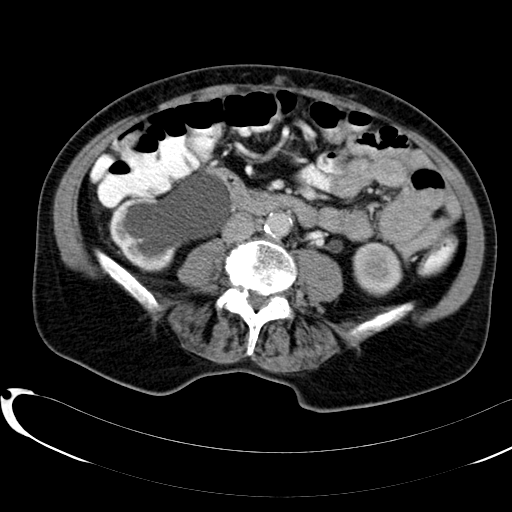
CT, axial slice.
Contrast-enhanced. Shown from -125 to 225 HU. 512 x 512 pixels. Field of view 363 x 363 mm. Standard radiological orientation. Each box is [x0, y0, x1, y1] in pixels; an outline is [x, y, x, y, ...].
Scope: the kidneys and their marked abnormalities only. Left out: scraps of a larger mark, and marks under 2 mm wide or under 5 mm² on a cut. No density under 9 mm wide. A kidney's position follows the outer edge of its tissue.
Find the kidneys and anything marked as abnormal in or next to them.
Right kidney tissue: [109, 197, 178, 273]. Left kidney [351, 241, 404, 298], cut through its lower third.